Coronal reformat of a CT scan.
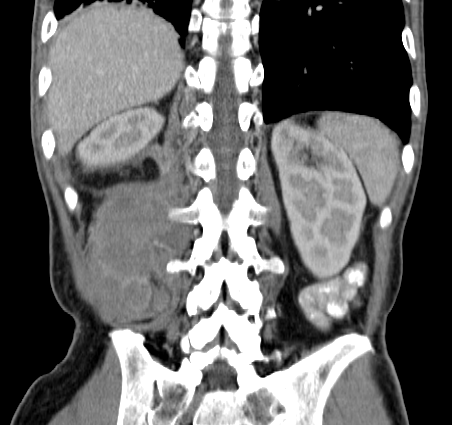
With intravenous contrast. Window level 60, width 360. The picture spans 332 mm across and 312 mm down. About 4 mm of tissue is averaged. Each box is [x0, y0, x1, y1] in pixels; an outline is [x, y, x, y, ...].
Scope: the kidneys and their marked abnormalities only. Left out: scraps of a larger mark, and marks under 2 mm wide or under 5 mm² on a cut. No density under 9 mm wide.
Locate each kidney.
Right kidney [75, 104, 165, 169]. Left kidney [270, 118, 369, 279].
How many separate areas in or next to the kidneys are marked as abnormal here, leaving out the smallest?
None.
No abnormality is recorded in either kidney on this cut.